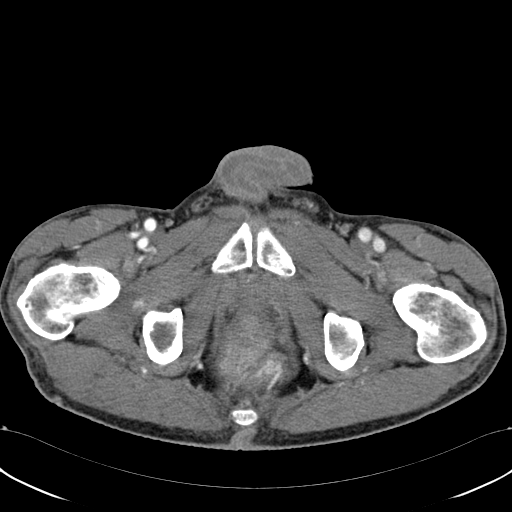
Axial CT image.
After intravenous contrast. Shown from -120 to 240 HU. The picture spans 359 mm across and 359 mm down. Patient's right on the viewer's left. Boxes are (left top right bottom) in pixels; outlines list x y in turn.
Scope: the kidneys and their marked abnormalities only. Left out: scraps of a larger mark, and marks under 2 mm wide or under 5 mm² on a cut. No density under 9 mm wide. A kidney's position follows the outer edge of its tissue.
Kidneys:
No kidney is on this slice, which lies about 18 cm below the level of the kidney.